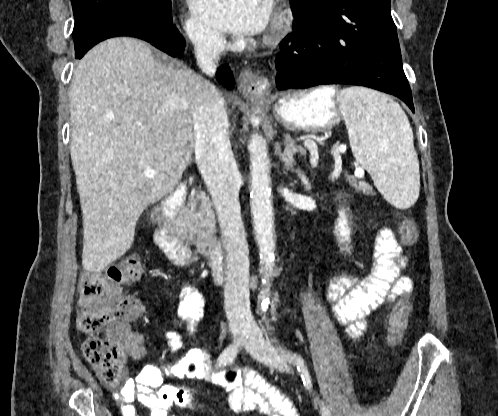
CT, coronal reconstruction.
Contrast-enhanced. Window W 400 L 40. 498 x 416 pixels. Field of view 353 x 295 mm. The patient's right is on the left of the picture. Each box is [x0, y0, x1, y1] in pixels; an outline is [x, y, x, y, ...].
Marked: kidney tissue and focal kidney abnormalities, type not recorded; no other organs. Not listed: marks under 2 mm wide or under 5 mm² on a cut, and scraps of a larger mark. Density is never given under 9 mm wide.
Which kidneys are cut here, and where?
No right kidney on this image. Left kidney tissue: outline [340, 209, 346, 209, 347, 210, 346, 213, 348, 218, 348, 225, 350, 229, 350, 248, 347, 251, 340, 248, 337, 245, 337, 231, 335, 224, 337, 221, 338, 211].
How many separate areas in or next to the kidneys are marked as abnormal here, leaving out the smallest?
One.
- The left kidney has an abnormality of 8 by 8 mm, at [336, 198, 350, 210].